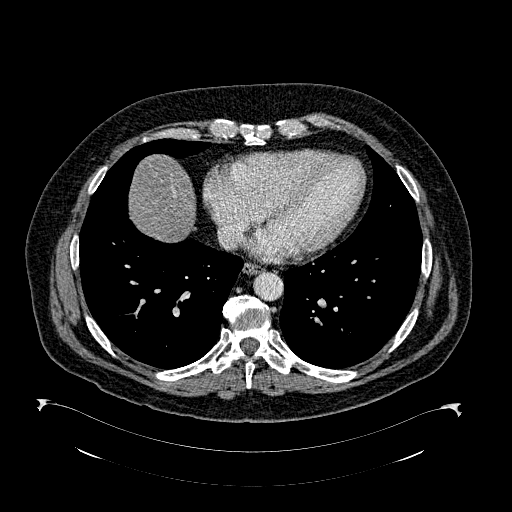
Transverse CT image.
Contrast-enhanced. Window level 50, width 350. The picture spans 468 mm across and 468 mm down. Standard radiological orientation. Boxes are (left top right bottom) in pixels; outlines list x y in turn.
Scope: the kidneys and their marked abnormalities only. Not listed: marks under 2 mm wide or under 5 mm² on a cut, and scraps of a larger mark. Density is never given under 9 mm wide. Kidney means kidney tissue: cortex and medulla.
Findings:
The slice lies above the level of the kidneys, by about 9 cm; no kidney tissue is cut.